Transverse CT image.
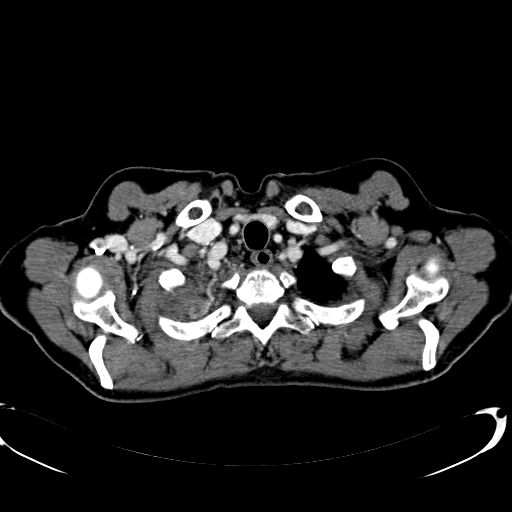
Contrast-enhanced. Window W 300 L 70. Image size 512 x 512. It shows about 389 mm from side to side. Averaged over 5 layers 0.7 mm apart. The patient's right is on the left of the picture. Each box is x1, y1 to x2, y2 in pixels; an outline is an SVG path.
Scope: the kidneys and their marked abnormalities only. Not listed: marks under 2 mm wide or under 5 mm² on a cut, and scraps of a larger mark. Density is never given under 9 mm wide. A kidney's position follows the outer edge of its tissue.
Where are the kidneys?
No kidney is on this slice, which lies about 27 cm above the level of the kidney.
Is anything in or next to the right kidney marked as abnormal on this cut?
No.
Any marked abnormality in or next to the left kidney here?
No.